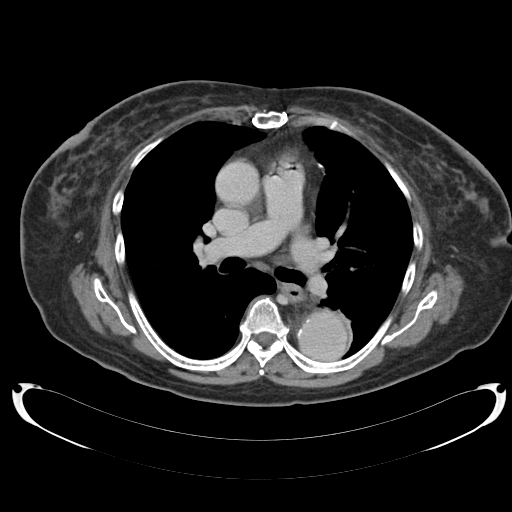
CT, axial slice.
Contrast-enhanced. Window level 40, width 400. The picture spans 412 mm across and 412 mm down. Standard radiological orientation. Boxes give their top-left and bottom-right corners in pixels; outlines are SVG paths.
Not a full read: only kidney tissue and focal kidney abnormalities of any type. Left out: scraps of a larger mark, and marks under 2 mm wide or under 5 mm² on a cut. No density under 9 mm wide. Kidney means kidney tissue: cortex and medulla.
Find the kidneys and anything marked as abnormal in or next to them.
This slice is roughly 15 cm above the level of the kidneys and shows no kidney.